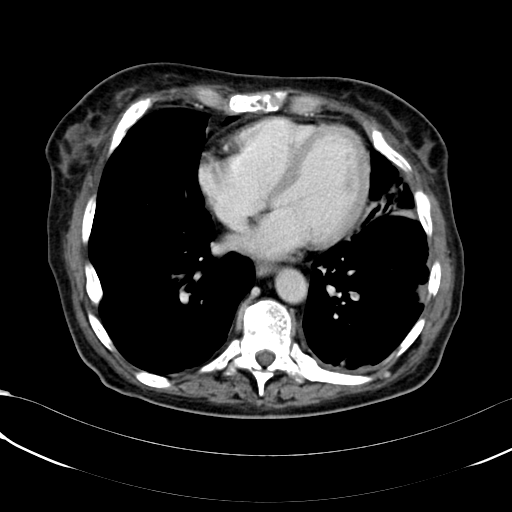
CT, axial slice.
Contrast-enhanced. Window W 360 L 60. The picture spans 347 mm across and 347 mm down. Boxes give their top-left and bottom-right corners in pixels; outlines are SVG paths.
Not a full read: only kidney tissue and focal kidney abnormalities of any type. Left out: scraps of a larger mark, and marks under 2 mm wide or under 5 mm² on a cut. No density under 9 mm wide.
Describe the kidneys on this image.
No kidney is on this slice, which lies roughly 6 cm above the level of the kidneys.